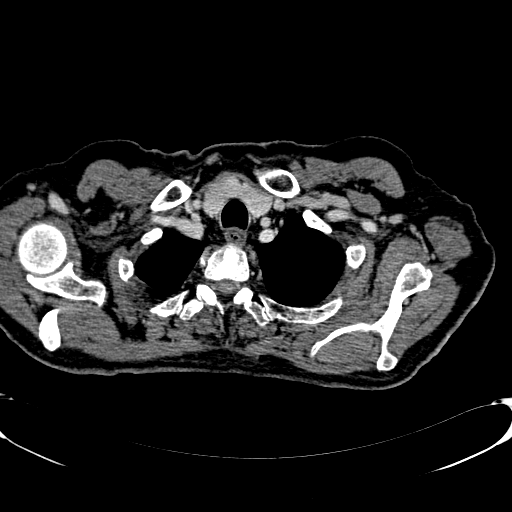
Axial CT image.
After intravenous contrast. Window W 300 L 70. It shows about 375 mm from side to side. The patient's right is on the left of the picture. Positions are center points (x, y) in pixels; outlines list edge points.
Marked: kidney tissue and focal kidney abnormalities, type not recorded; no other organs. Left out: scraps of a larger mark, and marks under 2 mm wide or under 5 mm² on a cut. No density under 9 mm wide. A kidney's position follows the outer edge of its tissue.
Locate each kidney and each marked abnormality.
This slice is about 25 cm above the level of the kidneys and shows no kidney.